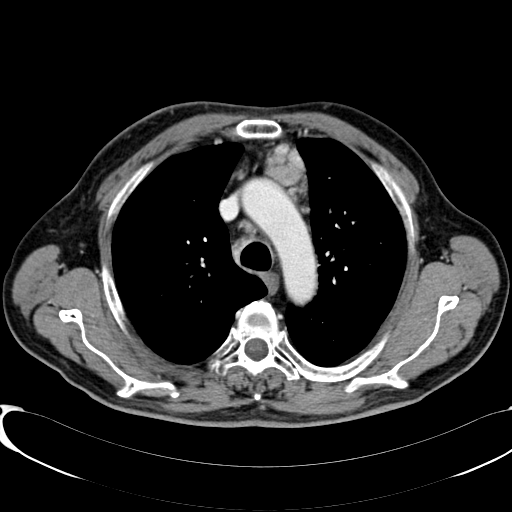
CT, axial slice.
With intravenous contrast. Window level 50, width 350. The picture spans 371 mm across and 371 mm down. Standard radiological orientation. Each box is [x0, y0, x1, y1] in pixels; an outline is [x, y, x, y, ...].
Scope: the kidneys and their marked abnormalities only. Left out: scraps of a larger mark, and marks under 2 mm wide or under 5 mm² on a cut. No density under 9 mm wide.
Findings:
The slice lies above the level of the kidneys, by about 18 cm; no kidney tissue is cut.